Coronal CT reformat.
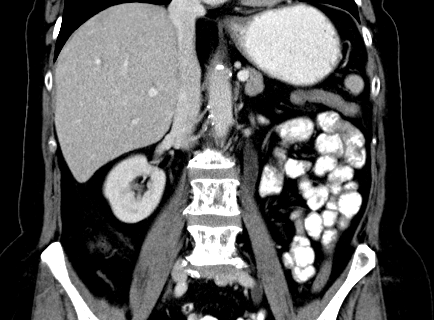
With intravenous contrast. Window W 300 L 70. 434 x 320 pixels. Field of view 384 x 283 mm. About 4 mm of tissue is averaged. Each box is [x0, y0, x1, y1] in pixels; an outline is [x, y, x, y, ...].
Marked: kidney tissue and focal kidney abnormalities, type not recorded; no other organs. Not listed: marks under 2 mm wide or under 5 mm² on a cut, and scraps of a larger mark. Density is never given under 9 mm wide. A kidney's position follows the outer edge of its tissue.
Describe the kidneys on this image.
Right kidney tissue: [103, 153, 167, 226]. The left kidney is not seen on this cut.
The right kidney shows no marked lesion here.